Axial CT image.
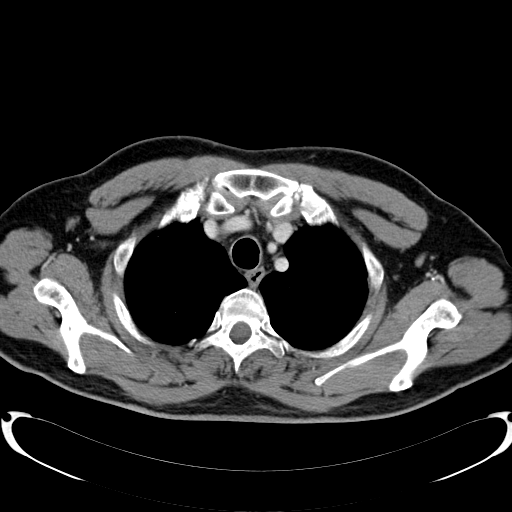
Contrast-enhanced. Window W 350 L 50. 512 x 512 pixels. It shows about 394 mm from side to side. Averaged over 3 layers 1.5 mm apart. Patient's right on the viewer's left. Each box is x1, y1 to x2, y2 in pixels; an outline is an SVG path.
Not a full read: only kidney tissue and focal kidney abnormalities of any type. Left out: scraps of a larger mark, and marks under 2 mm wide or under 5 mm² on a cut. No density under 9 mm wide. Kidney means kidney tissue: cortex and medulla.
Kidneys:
The slice lies above the level of the kidneys, by about 23 cm; no kidney tissue is cut.